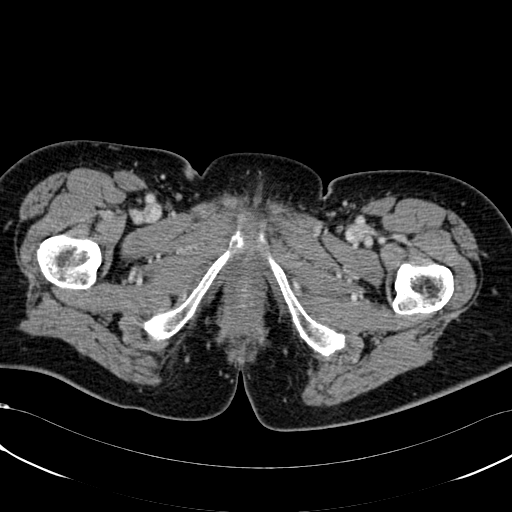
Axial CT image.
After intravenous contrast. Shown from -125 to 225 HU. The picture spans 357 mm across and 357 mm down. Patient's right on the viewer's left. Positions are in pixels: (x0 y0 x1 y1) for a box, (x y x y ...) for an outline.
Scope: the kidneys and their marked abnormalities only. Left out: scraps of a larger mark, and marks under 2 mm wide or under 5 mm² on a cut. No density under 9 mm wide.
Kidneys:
No kidney is on this slice, which lies about 18 cm below the level of the kidneys.